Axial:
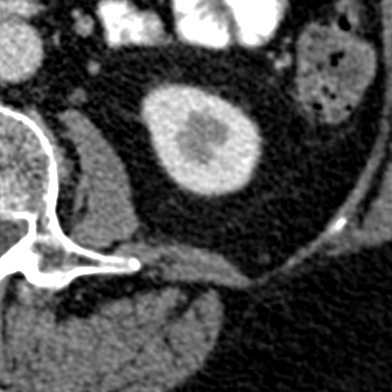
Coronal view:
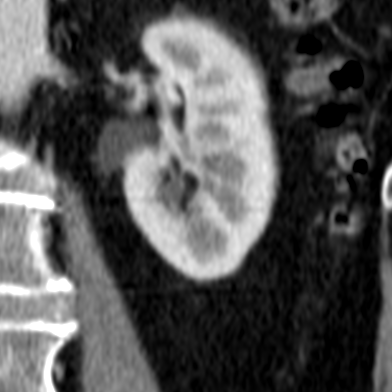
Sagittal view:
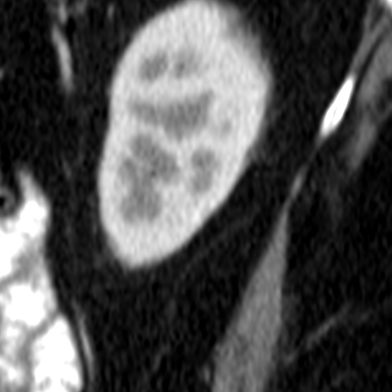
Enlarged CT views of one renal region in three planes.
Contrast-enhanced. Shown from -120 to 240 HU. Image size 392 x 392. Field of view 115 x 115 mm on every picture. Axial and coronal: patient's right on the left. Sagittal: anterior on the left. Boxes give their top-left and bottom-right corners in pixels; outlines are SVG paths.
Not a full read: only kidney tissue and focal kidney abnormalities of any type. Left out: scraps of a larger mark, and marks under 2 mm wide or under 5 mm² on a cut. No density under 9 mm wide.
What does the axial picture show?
Left kidney x1=138 y1=80 x2=263 y2=199, cut through its lower pole.
The left kidney shows no marked lesion here.
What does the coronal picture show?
The left renal parenchyma is at x1=120 y1=10 x2=280 y2=288.
The left kidney shows no marked lesion here.
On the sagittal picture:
Left kidney x1=95 y1=0 x2=274 y2=272.
No lesion is recorded in the left kidney on this cut.